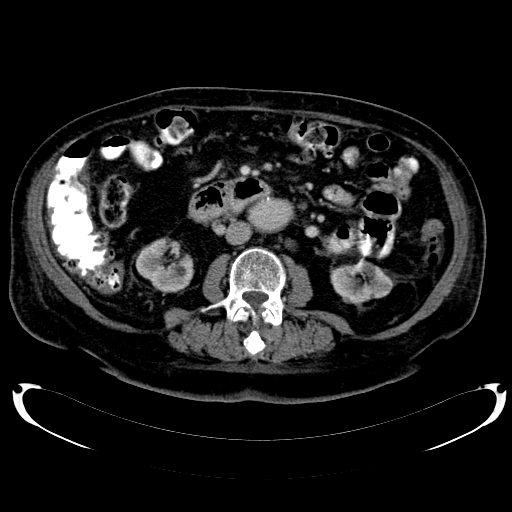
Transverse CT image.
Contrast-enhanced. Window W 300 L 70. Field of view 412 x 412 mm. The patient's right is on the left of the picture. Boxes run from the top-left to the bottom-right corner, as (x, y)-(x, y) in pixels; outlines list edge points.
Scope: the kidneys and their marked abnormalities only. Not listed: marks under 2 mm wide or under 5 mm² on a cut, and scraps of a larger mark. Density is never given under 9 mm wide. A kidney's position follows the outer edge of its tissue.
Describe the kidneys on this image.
Right kidney tissue: outline (160, 239) (165, 239) (167, 244) (178, 242) (180, 247) (180, 253) (184, 256) (188, 255) (193, 261) (193, 277) (191, 278) (189, 285) (183, 291) (160, 291) (153, 285) (151, 281) (147, 280) (137, 271) (136, 262) (140, 252) (144, 247). Left kidney tissue: outline (359, 261) (364, 262) (363, 270) (367, 274) (369, 274) (376, 266) (392, 280) (394, 286) (388, 296) (383, 298) (376, 298) (375, 294) (372, 293) (370, 295) (369, 301) (362, 304) (354, 304) (345, 302) (334, 291) (331, 282) (332, 271) (339, 267) (351, 267) (356, 265), at the level of its lower third.
- 7 by 5 mm focal lesion of the right kidney, anterior part, at (163, 235)-(172, 245).
- 9 by 6 mm focal lesion of the right kidney, medial part, at (174, 265)-(187, 277).
- 10 by 10 mm focal lesion of the left kidney, anterolateral part, at (362, 261)-(376, 275); about 40 HU inside, darker than the nearby kidney tissue (about 85 HU).
- The left kidney has a focal lesion of 5 by 5 mm, posterolateral part, at (369, 292)-(377, 300).